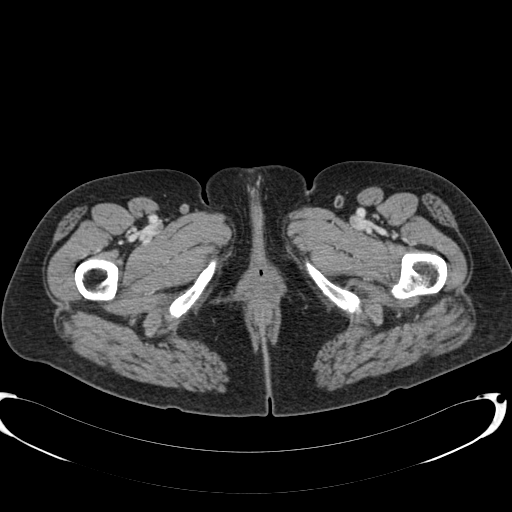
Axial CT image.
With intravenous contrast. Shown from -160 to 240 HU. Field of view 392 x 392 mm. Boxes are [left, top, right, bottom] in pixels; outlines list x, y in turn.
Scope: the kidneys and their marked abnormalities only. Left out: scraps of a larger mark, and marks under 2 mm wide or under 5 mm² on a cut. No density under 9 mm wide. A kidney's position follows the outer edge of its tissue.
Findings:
No kidney is on this slice, which lies about 23 cm below the level of the kidneys.